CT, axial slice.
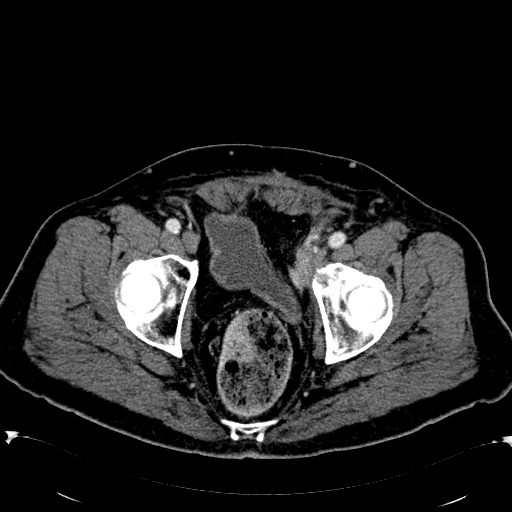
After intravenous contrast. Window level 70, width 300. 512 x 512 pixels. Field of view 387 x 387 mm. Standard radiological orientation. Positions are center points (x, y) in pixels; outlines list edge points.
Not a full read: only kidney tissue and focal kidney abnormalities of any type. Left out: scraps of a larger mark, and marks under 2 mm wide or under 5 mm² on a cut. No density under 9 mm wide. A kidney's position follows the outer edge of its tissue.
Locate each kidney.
The slice lies below the level of the kidneys, by roughly 16 cm; no kidney tissue is cut.
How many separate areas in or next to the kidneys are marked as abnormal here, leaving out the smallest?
None.